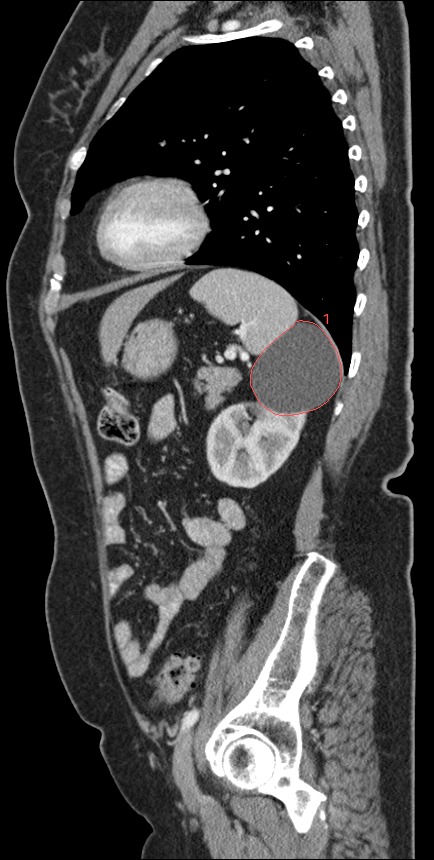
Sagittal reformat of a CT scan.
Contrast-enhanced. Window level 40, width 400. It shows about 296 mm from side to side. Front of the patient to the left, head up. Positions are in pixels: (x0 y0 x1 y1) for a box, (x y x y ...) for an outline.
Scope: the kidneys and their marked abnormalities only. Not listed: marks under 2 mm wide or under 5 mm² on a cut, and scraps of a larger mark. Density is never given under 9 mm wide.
Left kidney tissue: outline (249 401 260 401 274 412 280 414 292 414 303 411 308 412 306 415 305 423 298 442 283 465 268 479 258 486 253 489 244 489 229 486 216 478 208 462 207 437 212 424 218 415 226 408 234 404 242 403 245 407).
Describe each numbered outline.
1. Abnormality of the left kidney, posterior part, 65 x 57 mm, mean about 5 HU, near water density, darker than the nearby kidney tissue (about 110 HU).